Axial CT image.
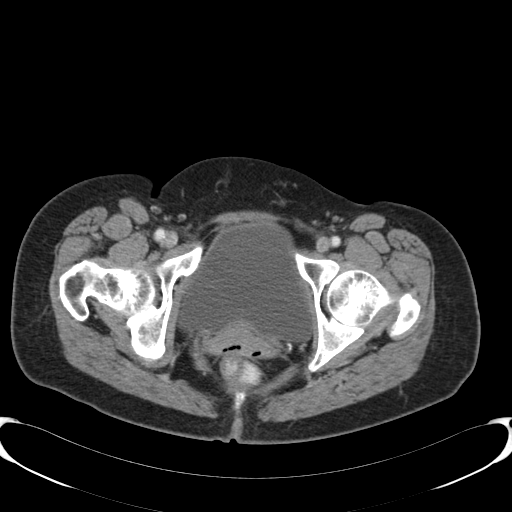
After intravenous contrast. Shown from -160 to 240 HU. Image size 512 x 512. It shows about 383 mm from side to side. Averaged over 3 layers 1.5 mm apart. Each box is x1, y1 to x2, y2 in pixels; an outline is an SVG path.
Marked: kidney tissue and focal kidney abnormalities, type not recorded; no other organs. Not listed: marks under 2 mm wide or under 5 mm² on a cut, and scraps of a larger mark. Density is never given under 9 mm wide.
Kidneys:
This slice is about 17 cm below the level of the kidneys and shows no kidney.